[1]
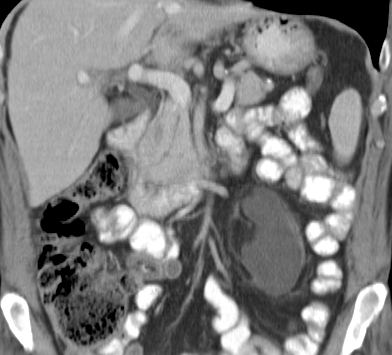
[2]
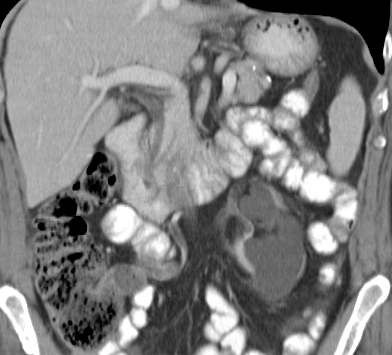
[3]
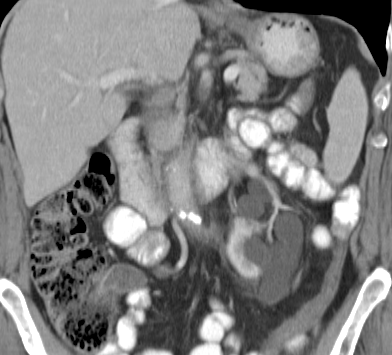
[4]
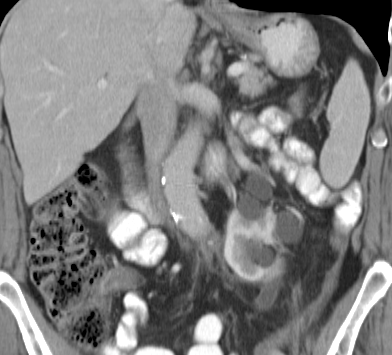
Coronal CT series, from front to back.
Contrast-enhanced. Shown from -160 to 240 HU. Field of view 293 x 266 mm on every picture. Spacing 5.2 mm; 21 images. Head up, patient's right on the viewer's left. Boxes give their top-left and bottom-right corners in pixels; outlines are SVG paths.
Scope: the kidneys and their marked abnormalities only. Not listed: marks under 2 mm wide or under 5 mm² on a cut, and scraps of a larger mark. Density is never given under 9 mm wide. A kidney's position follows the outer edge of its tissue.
Left kidney: first seen on image 2. On image 3, left kidney x1=225 y1=218 x2=263 y2=278. Images 1 to 4: no lesion recorded.
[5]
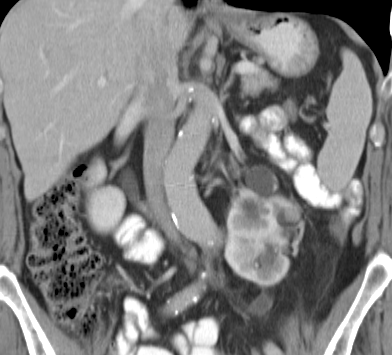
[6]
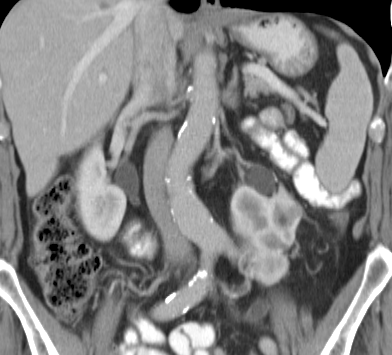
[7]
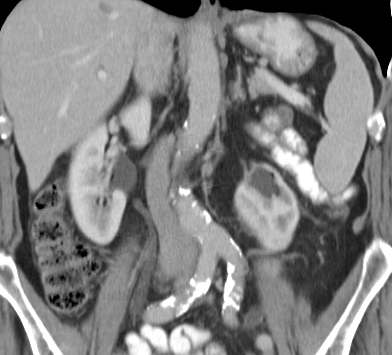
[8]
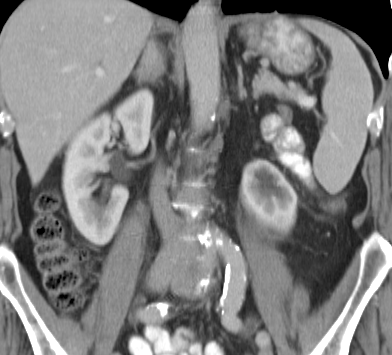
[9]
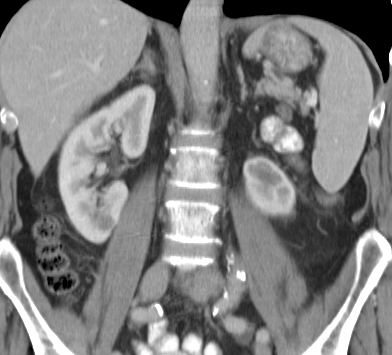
The right kidney comes into view on image 5. Image 7: left kidney x1=233 y1=163 x2=302 y2=255. 8 mm lesion of the left kidney, lateral part, at the junction of the lower pole and mid portion, on image 6 at x1=282 y1=245 x2=290 y2=253. The right kidney shows a lesion that goes on past image 9.
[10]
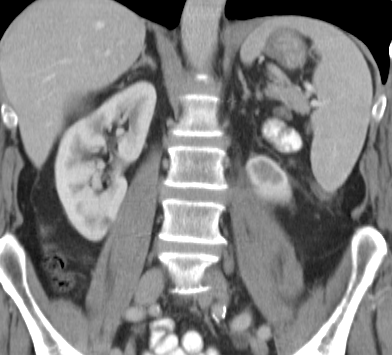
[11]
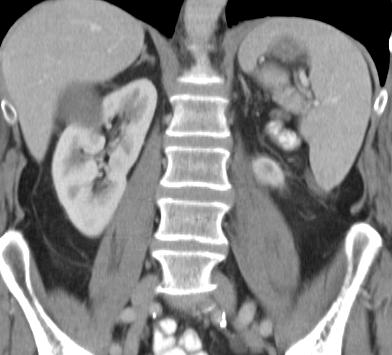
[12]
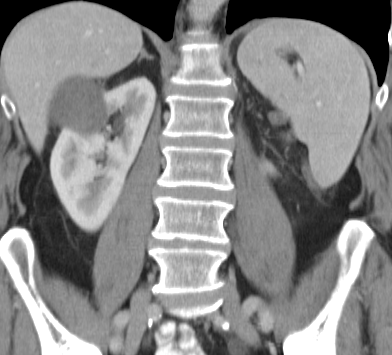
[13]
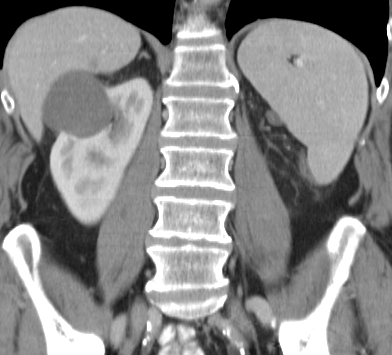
Image 11: right kidney outline M142 77H145L151 82L157 92V105L155 107L154 116L147 131L145 140L143 142L138 157L127 173L126 186L122 198L111 221L99 236H86L76 228L67 216L66 211L60 202L58 194L56 192L52 176V161L55 149L62 133L66 129L65 125L70 122H79L89 127H99L102 123L101 99L121 88L124 85L128 84L131 81L137 80Z and left kidney x1=250 y1=154 x2=286 y2=188. Lesion of the right kidney, medial lower pole, 13 mm, seen from image 9 to 10; on image 9 it is at x1=99 y1=213 x2=116 y2=232; average density 60 HU, lower than the kidney tissue beside it (about 120 HU). A further lesion on the right goes on past image 13. The left kidney ends on image 11.
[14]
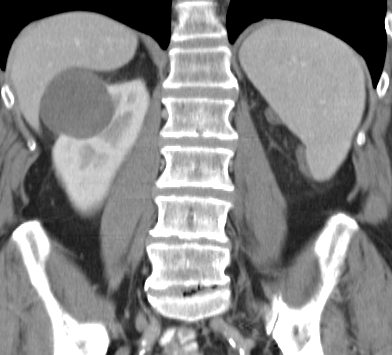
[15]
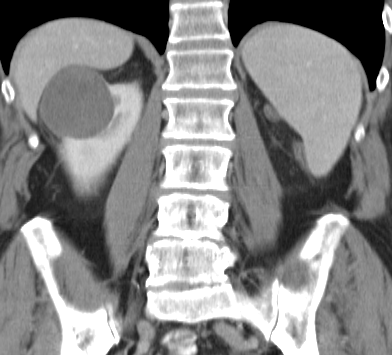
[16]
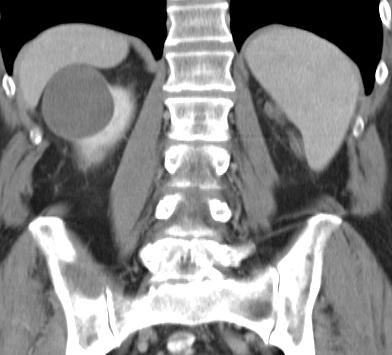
Image 14: right kidney outline M135 78H140L145 83L147 91L149 93V104L137 139L131 148L130 152L120 166L110 191L103 203L99 208L92 212H80L72 204L66 190L59 180L53 161L54 145L61 134H66L74 138H89L103 130L111 121L115 110L114 104L107 93L106 85L117 84L124 80H132Z. A lesion on the right continues beyond image 16.
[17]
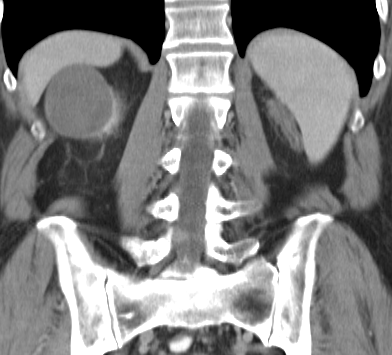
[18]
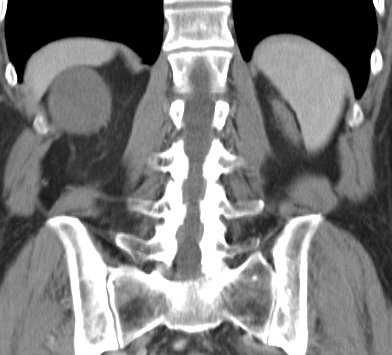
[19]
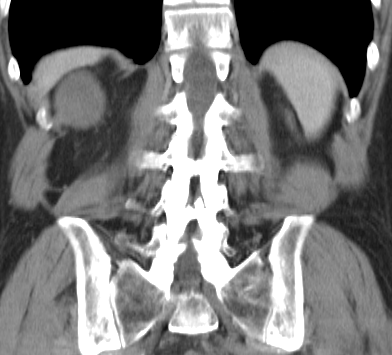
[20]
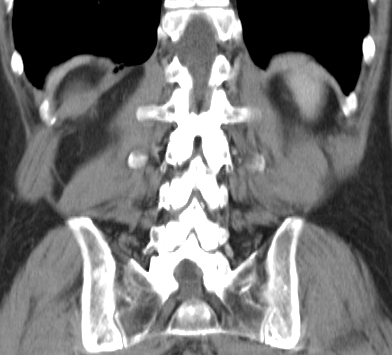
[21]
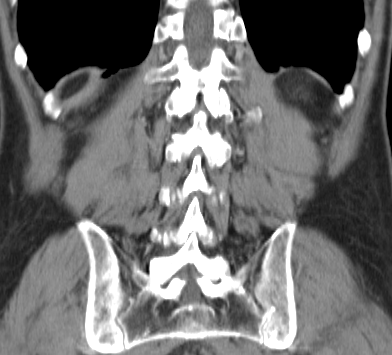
On image 17, right kidney outline M113 91L116 92L115 97L118 108V116L116 118L115 124L112 126L110 132L103 133L100 136H94L95 133L100 130L101 127L110 117V112L112 109V102L113 101L112 96Z. The right kidney has a lesion of 59 mm, lateral upper pole, seen from image 10 to 20; on image 15 it is at outline M70 64L92 66L97 68L102 77L108 82V89L115 101L112 120L103 131L92 138H63L52 134L39 115L38 107L42 91L56 72Z; attenuation near 35 HU, hypodense to the adjacent parenchyma (140 HU). Right kidney: last seen on image 17.
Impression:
The right kidney measures about 13.5 cm from pole to pole (tissue volume about 200 mL), with two marked lesions.
Left kidney: about 10.5 cm long, about 70 mL of kidney tissue, one marked lesion.